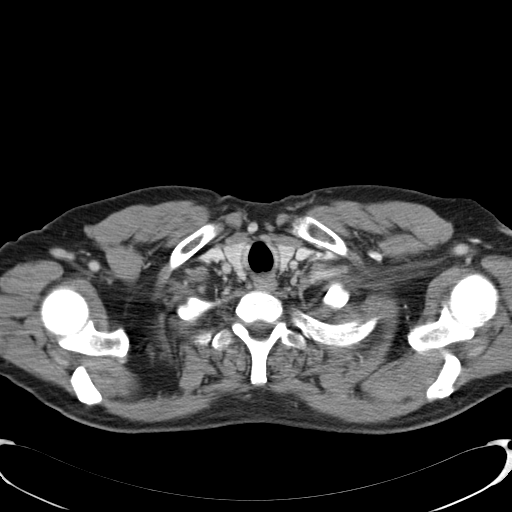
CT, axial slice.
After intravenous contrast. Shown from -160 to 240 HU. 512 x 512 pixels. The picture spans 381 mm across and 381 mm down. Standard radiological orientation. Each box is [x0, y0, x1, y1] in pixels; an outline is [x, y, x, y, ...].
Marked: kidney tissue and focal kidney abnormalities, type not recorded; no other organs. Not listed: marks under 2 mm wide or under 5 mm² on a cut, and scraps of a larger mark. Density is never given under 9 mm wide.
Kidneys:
The slice lies above the level of the kidneys, by roughly 29 cm; no kidney tissue is cut.